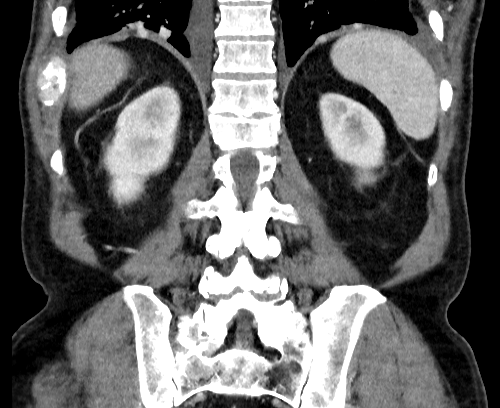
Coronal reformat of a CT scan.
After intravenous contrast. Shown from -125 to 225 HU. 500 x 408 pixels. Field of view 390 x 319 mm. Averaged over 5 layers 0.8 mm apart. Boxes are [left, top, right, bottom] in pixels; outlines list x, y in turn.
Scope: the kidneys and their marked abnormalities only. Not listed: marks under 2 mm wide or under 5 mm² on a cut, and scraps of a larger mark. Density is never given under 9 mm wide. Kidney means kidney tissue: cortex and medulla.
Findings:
Right kidney tissue: [103, 82, 182, 203]. The left renal parenchyma is at [318, 90, 387, 184].
No focal abnormality is marked in either kidney on this image.